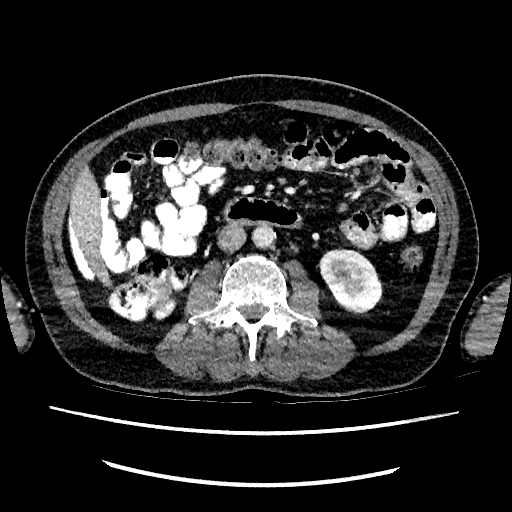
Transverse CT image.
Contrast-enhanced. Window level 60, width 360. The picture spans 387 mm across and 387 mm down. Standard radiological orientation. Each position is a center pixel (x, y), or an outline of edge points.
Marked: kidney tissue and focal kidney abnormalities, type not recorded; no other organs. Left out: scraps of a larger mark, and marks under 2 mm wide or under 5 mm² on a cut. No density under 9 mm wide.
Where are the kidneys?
No right kidney on this image. Left kidney tissue: outline (337, 249) (352, 250) (363, 255) (376, 271) (378, 281) (381, 284) (381, 295) (377, 302) (374, 304) (374, 306) (369, 310) (360, 312) (353, 311) (350, 308) (343, 306) (332, 294) (331, 289) (328, 287) (323, 276) (321, 275) (321, 258) (327, 251); the slice crosses its lower pole.
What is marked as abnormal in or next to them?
No focal abnormality is marked in the left kidney on this image.